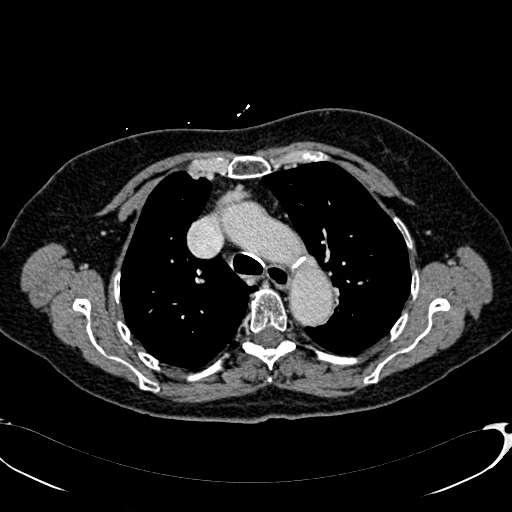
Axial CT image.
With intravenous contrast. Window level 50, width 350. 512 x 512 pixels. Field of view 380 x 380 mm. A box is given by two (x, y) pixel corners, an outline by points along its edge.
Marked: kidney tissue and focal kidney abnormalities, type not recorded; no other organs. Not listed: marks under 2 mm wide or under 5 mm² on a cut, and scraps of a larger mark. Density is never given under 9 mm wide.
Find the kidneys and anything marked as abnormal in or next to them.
This slice is roughly 19 cm above the level of the kidneys and shows no kidney.